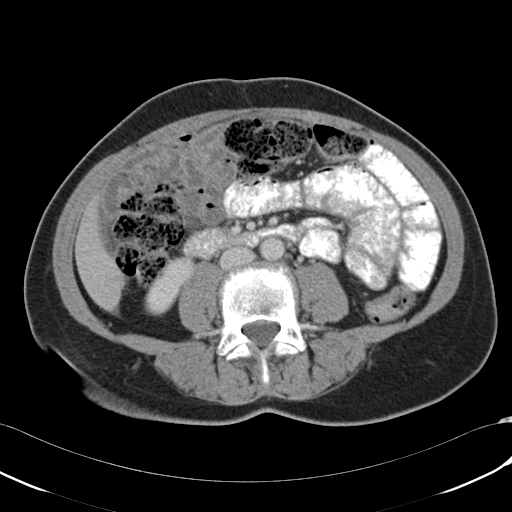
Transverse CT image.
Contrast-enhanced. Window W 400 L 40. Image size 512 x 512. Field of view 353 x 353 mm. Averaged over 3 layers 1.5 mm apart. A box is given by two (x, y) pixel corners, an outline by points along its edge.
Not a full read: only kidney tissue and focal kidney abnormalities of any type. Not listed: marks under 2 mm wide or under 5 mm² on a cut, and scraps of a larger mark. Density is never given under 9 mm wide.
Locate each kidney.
The right renal parenchyma is at (145, 256)-(195, 315), cut through its lower pole. The left kidney is not seen on this cut.
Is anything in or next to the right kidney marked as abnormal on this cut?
No. No focal lesion is recorded in the right kidney on this cut.
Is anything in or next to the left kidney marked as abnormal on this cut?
No.